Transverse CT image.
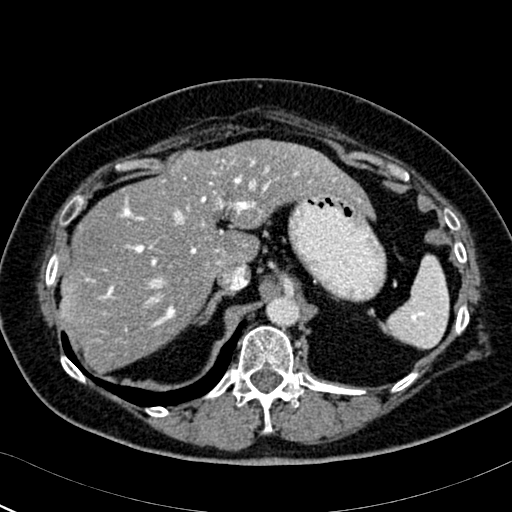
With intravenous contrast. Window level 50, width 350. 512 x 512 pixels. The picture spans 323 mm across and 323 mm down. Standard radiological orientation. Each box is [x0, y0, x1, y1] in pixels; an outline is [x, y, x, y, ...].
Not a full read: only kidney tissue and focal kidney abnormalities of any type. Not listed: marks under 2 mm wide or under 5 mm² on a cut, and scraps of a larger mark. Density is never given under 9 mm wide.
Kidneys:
The slice lies above the level of the kidneys, by less than 3 cm; no kidney tissue is cut.